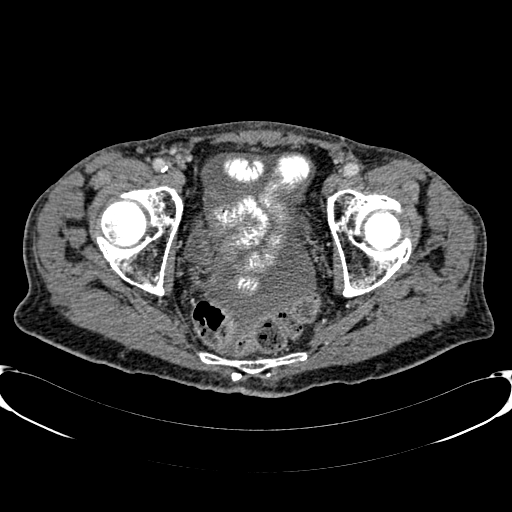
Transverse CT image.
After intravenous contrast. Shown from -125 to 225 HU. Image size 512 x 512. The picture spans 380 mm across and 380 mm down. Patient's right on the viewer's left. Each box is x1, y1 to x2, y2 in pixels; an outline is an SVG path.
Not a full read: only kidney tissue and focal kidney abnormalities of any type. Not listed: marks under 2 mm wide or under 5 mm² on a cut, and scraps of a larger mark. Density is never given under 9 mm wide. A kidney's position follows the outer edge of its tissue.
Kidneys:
The slice lies below the level of the kidneys, by about 18 cm; no kidney tissue is cut.